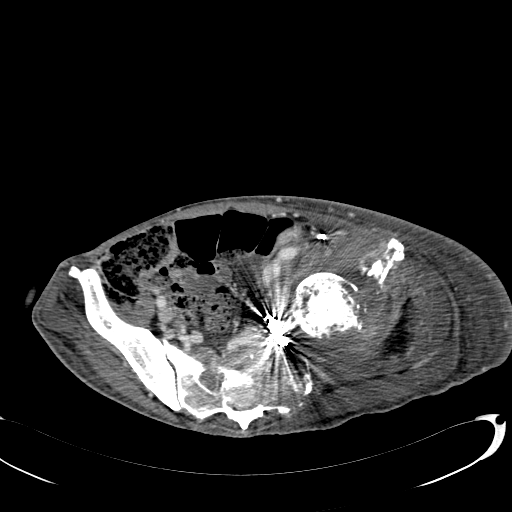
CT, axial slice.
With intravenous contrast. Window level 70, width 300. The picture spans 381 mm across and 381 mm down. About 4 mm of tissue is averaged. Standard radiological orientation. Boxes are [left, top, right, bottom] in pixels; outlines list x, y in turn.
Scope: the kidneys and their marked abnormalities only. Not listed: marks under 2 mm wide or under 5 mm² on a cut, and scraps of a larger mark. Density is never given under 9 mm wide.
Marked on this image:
This slice is roughly 6 cm below the level of the kidney and shows no kidney.